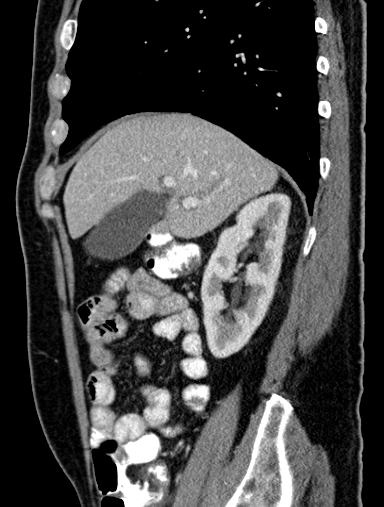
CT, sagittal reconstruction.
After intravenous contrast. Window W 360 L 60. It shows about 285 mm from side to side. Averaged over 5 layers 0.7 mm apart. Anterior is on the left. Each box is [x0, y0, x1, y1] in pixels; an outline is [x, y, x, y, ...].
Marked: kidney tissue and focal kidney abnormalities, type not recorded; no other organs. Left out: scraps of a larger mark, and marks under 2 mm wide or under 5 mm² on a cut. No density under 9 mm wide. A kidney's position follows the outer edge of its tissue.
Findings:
Right kidney tissue: outline [271, 194, 282, 194, 290, 198, 290, 210, 285, 229, 285, 240, 282, 246, 282, 261, 279, 275, 274, 287, 274, 294, 263, 319, 252, 334, 248, 342, 237, 352, 225, 358, 216, 358, 209, 348, 208, 337, 206, 333, 205, 315, 202, 300, 202, 282, 205, 270, 209, 264, 213, 253, 218, 246, 221, 234, 228, 228, 235, 226, 237, 224, 238, 214, 242, 209, 251, 202].
No focal abnormality is marked in the right kidney on this image.